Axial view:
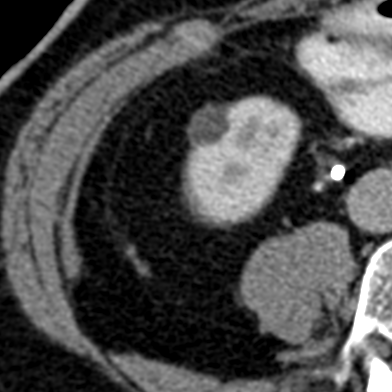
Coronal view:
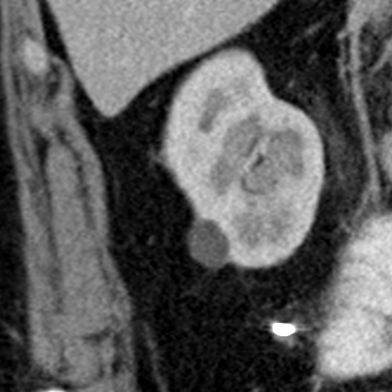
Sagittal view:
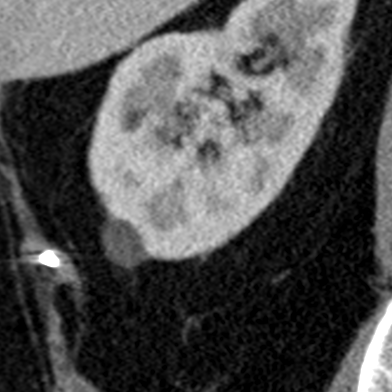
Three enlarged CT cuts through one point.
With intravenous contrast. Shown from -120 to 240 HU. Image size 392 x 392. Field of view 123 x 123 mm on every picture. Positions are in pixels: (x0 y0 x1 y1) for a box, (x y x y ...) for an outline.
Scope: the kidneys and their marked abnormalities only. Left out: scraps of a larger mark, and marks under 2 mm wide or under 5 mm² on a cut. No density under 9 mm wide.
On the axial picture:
Right kidney tissue: outline (246 98 269 98 276 104 288 107 298 117 300 139 294 147 289 164 284 169 281 180 275 187 272 196 262 207 256 210 255 214 235 224 211 224 194 212 190 205 185 193 185 169 188 165 192 148 206 147 218 142 229 130 232 106 244 101), cut through its lower pole.
1.8 x 1.2 cm lesion of the right kidney, anterolateral part, at (183 99 233 151); attenuation near 10 HU, close to water in density, lower than the kidney tissue beside it (about 130 HU).
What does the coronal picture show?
Right kidney tissue: outline (236 49 242 49 252 56 261 68 265 82 282 103 294 110 301 111 313 121 324 153 324 178 314 217 307 235 288 259 266 268 248 269 231 261 229 242 220 226 213 220 202 220 198 218 195 209 178 185 164 159 166 127 173 101 179 89 190 74 200 65 223 51 233 51).
- Lesion of the right kidney, lateral lower pole, 1.7 x 1.3 cm, at (184 217 233 273).
- Lesion of the right kidney, lateral part, 0.7 x 0.6 cm, at (194 111 218 136).
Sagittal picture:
Right kidney tissue: outline (243 0 357 0 355 16 345 37 345 58 340 82 336 87 333 97 333 103 326 111 303 157 298 162 286 183 282 186 278 195 247 226 223 245 203 255 179 260 155 258 146 251 143 237 128 221 111 217 104 200 96 189 91 170 90 155 100 111 104 105 117 68 137 47 165 33 191 33 203 29 220 28).
The right kidney has a lesion of 1.8 x 1.4 cm, anterior lower pole, at (98 217 152 272).
Lesion of the right kidney, anterior part, 0.9 x 0.6 cm, at (117 108 146 136).
The lesion at (183 99 233 151) (axial), (184 217 233 273) (coronal) and (98 217 152 272) (sagittal) is one and the same: right kidney, anterolateral lower pole, 14 mm wide, 16 mm deep and 16 mm tall on these cuts.